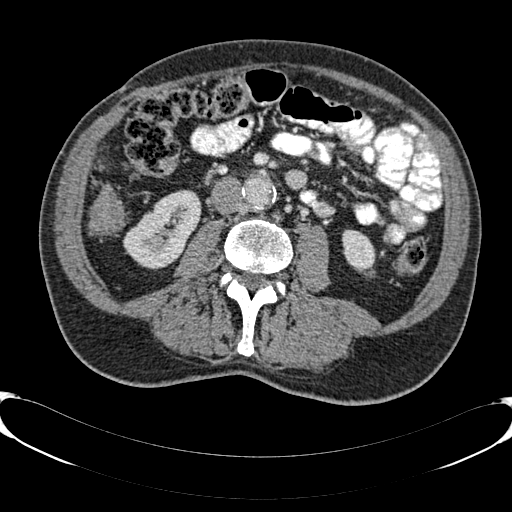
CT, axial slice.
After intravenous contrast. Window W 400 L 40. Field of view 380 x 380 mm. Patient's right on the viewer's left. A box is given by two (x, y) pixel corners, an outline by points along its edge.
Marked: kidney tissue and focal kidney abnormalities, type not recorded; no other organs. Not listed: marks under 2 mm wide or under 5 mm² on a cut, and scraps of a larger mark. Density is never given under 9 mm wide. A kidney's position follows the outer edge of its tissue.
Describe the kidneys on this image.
Right kidney tissue: (123, 188)-(203, 269), cut through its lower third. Left kidney tissue: (342, 228)-(378, 274), cut through its lower third.
No focal abnormality is marked in either kidney on this image.